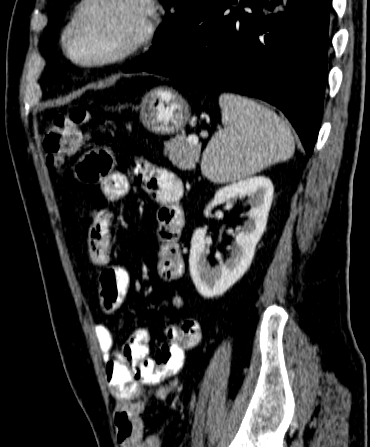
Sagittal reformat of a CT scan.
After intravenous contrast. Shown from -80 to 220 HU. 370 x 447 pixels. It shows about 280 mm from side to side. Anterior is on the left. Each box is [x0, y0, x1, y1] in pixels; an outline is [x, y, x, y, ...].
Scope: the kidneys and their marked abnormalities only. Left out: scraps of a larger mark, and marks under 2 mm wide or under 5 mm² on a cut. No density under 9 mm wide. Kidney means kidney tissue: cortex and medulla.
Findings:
The left renal parenchyma is at [187, 174, 276, 301].
No focal abnormality is marked in the left kidney on this image.